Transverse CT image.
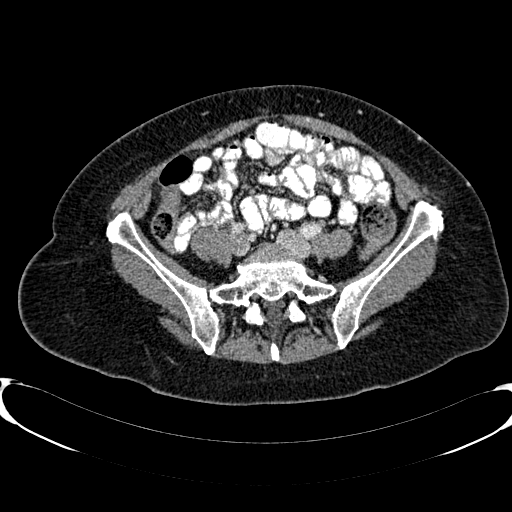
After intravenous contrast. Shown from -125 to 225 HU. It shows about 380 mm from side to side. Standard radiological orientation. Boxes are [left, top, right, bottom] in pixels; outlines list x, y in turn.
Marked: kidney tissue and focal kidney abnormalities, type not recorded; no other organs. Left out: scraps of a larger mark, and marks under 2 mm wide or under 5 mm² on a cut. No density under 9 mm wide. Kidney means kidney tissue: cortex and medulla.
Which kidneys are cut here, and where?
The slice lies below the level of the kidneys, by roughly 6 cm; no kidney tissue is cut.
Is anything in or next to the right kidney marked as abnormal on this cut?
No.
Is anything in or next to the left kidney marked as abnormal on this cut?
No.